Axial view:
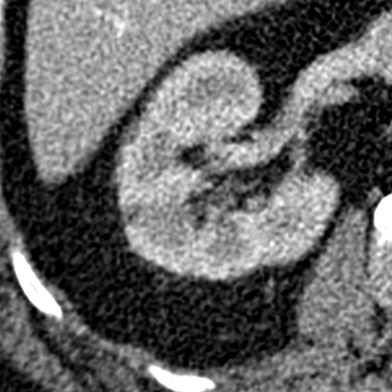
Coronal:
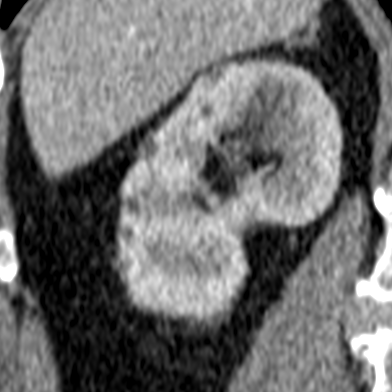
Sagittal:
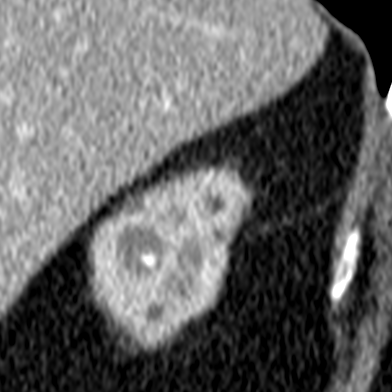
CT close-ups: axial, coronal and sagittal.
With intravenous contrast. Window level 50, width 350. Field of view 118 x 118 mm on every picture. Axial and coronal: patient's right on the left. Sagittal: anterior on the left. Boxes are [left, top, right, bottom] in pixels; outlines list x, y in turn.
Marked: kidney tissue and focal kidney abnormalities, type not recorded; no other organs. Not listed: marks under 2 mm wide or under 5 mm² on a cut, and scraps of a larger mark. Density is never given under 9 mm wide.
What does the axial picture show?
Right kidney tissue: outline [198, 54, 223, 54, 244, 64, 254, 74, 260, 86, 262, 113, 257, 121, 238, 134, 233, 134, 223, 139, 210, 139, 206, 142, 199, 142, 185, 151, 185, 161, 192, 168, 197, 178, 195, 193, 192, 198, 193, 208, 204, 219, 212, 219, 224, 212, 247, 212, 251, 209, 261, 209, 265, 202, 269, 201, 284, 186, 300, 178, 307, 178, 312, 175, 327, 176, 335, 184, 335, 192, 337, 194, 335, 208, 327, 219, 327, 224, 322, 234, 301, 258, 295, 258, 290, 261, 275, 261, 262, 266, 251, 274, 233, 279, 206, 279, 204, 277, 193, 277, 188, 274, 175, 274, 171, 271, 164, 271, 159, 266, 143, 258, 130, 242, 130, 237, 125, 232, 125, 226, 133, 225, 138, 220, 143, 213, 143, 206, 139, 202, 130, 204, 126, 210, 120, 206, 120, 161, 123, 150, 140, 138, 143, 112, 148, 107, 149, 100, 164, 83, 164, 80, 186, 61], at the level of its mid portion.
Lesion of the right kidney, anterolateral part, 10 by 6 mm, at [118, 116, 143, 149].
Lesion of the right kidney, lateral part, 7 by 6 mm, at [120, 200, 145, 227].
Right renal lesion, at [193, 75, 215, 92]; seen only at its margin on this cut.
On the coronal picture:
Right kidney tissue: outline [242, 63, 272, 63, 280, 66, 292, 66, 299, 71, 308, 71, 312, 74, 329, 94, 340, 123, 343, 142, 340, 176, 330, 204, 311, 224, 306, 226, 284, 226, 272, 220, 263, 219, 257, 221, 244, 233, 241, 241, 241, 278, 228, 309, 216, 320, 204, 325, 191, 325, 162, 314, 151, 303, 140, 299, 126, 279, 122, 260, 122, 244, 129, 244, 134, 233, 130, 226, 124, 224, 123, 215, 126, 211, 139, 210, 141, 204, 137, 197, 124, 195, 123, 186, 125, 178, 140, 161, 148, 165, 153, 162, 160, 149, 154, 140, 156, 134, 195, 84, 201, 79, 208, 82, 221, 81, 234, 67].
Lesion of the right kidney, lateral part, 6 by 5 mm, at [116, 224, 136, 246].
6 by 6 mm lesion of the right kidney, lateral mid portion, at [119, 194, 144, 213].
9 by 7 mm lesion of the right kidney, lateral mid portion, at [135, 134, 162, 167].
Lesion of the right kidney, 10 by 7 mm, at [200, 59, 236, 85].
Right renal lesion, at [236, 79, 290, 124]; only its edge is cut here.
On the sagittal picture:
Right kidney tissue: outline [206, 171, 215, 171, 233, 177, 244, 193, 243, 203, 232, 229, 229, 232, 221, 227, 213, 229, 215, 239, 222, 241, 225, 247, 221, 277, 213, 297, 191, 321, 168, 331, 158, 340, 143, 345, 124, 344, 125, 328, 110, 317, 91, 279, 93, 241, 98, 231, 115, 214, 119, 212, 130, 216, 141, 210, 145, 193, 157, 185, 185, 176, 195, 176].
- Lesion of the right kidney, anterior part, 8 by 6 mm, at [118, 194, 146, 218].
- The right kidney has a lesion of 6 by 6 mm, lower pole, at [144, 301, 167, 324].
- 6 by 5 mm lesion of the right kidney, posterior part, at [203, 194, 228, 213].
- 5 by 5 mm lesion of the right kidney, posterior part, at [210, 224, 229, 245].
Axial [120, 200, 145, 227], coronal [119, 194, 144, 213] and sagittal [203, 194, 228, 213] show the same lesion: right kidney, lateral mid portion, 6 mm wide, 7 mm deep and 5 mm tall on these cuts.